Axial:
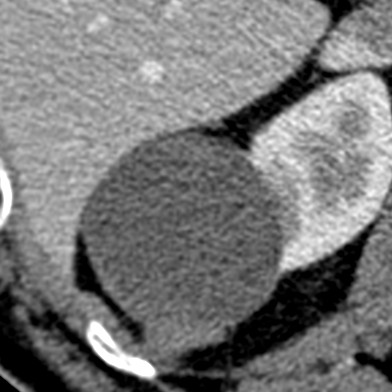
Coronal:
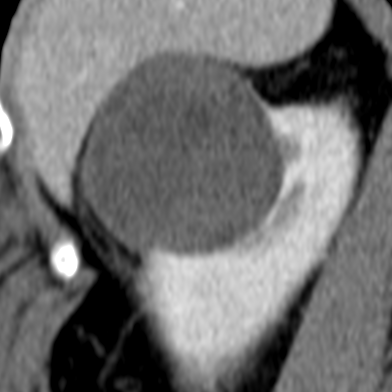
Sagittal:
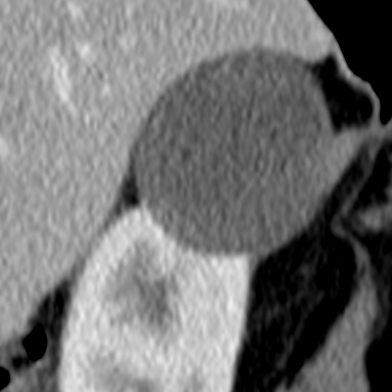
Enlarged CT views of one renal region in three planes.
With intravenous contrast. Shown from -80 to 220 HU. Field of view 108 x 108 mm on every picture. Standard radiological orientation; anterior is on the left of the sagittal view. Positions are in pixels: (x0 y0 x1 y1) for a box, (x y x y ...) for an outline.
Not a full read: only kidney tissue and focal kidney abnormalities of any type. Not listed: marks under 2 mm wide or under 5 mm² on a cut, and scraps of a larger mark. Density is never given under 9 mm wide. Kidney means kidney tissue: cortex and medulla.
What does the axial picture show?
Right kidney tissue: outline (349 75 376 75 383 87 388 90 388 103 391 106 391 118 391 186 388 189 388 194 383 197 383 202 377 213 372 216 369 224 362 228 355 238 350 238 344 246 328 249 322 257 317 257 307 263 300 263 292 271 289 271 282 281 275 284 272 280 280 262 280 247 285 242 285 224 280 216 282 204 261 181 260 174 250 164 247 155 255 147 255 139 283 111 297 105 299 100 313 94 316 89 321 89 335 83 338 78 346 78), cut through its upper third.
57 x 56 mm abnormality of the right kidney, lateral part, outline (183 127 195 130 204 138 227 143 240 151 247 152 247 157 260 173 261 180 282 203 280 215 285 223 285 243 280 248 280 263 268 290 258 303 239 319 227 325 217 325 213 328 156 328 125 311 112 298 111 294 103 288 98 271 90 259 87 240 77 230 90 192 123 157 140 143 151 140 169 130 178 130); mean about 35 HU, lower than the kidney tissue beside it (about 135 HU).
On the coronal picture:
Right kidney tissue: outline (269 106 336 106 344 112 354 130 358 144 358 166 354 186 350 193 347 208 341 216 324 254 310 271 282 315 260 338 251 354 245 358 243 365 235 368 230 376 223 378 215 388 190 388 178 376 174 359 167 354 152 320 145 311 142 295 144 254 150 249 159 247 166 247 179 253 217 252 255 228 276 201 279 175 284 164 284 152 276 142 266 122 265 113).
The right kidney has an abnormality of 59 x 55 mm, lateral upper third, outline (161 52 189 52 198 56 223 57 238 63 242 76 266 103 266 119 275 138 285 152 285 165 280 175 276 203 254 231 217 253 172 253 165 248 142 252 129 247 125 243 115 240 83 196 79 162 84 147 87 125 114 86 132 68).
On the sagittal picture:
Right kidney tissue: outline (140 204 148 204 158 210 167 225 178 236 207 253 246 253 259 260 257 268 249 274 247 312 238 347 235 377 229 391 61 391 59 381 64 332 71 309 76 280 89 255 108 228 119 216) (partly outside the picture).
- 60 x 53 mm abnormality of the right kidney, posterior upper third, outline (258 48 272 52 294 52 307 60 310 76 320 92 325 107 325 124 331 144 328 164 316 204 300 230 285 242 259 258 252 258 244 253 205 253 178 237 166 225 158 211 141 202 137 183 126 169 129 151 157 97 174 80 189 73 199 63 212 62 230 52 248 52).
The abnormality at (75 125 287 330) (axial), (77 50 287 255) (coronal) and (124 46 333 260) (sagittal) is one and the same: right kidney, lateral upper third, 57 x 56 x 58 mm (transverse x AP x craniocaudal).